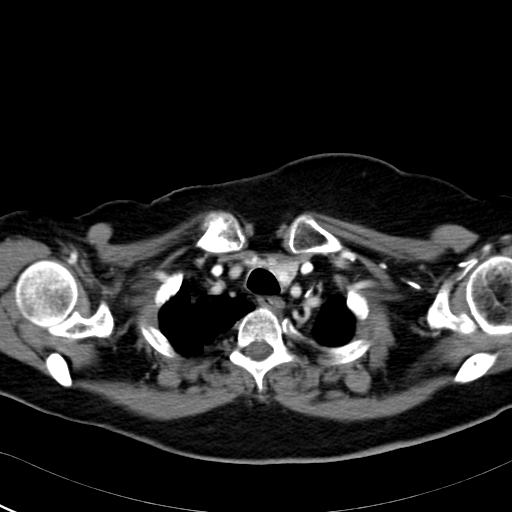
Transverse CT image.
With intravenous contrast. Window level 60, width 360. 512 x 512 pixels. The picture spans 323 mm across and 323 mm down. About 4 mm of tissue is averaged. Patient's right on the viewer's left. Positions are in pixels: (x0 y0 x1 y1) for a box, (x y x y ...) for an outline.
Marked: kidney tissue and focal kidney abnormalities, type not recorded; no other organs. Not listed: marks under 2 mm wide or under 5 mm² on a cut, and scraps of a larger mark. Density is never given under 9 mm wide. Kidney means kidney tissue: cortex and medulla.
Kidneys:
No kidney is on this slice, which lies roughly 24 cm above the level of the kidneys.